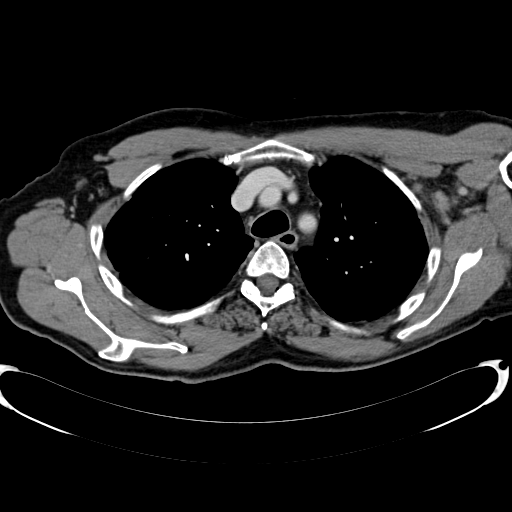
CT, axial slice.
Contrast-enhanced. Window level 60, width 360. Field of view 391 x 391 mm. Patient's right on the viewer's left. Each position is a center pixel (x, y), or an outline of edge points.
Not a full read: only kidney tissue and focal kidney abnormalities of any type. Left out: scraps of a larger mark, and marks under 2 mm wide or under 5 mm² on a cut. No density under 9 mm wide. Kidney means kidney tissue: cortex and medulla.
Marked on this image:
No kidney is on this slice, which lies about 23 cm above the level of the kidneys.